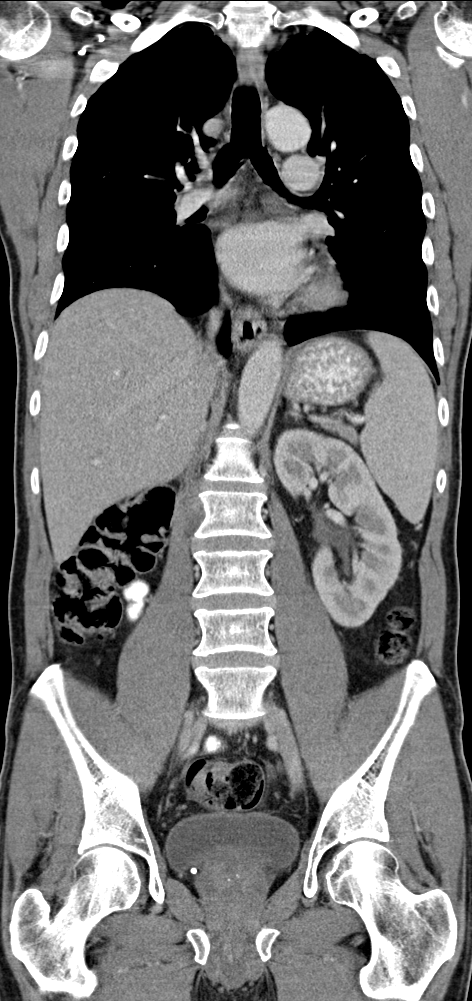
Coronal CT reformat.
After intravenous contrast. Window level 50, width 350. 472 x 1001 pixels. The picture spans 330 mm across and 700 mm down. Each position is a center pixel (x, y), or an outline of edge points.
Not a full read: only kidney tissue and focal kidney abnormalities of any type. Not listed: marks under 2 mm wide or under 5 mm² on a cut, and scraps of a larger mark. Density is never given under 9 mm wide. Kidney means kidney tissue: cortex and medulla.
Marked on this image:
The right renal fossa holds no kidney. Left kidney tissue: outline (290, 429) (306, 429) (328, 438) (341, 440) (350, 446) (360, 456) (368, 471) (370, 472) (371, 477) (376, 484) (378, 491) (395, 521) (395, 525) (397, 527) (398, 540) (400, 542) (402, 551) (400, 574) (398, 576) (397, 581) (378, 606) (372, 617) (361, 627) (354, 629) (346, 628) (332, 619) (320, 598) (314, 583) (314, 579) (312, 577) (312, 563) (315, 555) (318, 550) (326, 546) (331, 550) (333, 554) (335, 568) (338, 571) (341, 580) (346, 584) (349, 584) (353, 579) (354, 560) (355, 557) (358, 557) (361, 554) (362, 551) (362, 540) (355, 527) (354, 517) (345, 514) (336, 507) (331, 500) (329, 496) (329, 482) (332, 478) (332, 476) (326, 468) (317, 469) (314, 467) (313, 476) (308, 479) (304, 491) (298, 497) (292, 496) (283, 487) (275, 469) (275, 449) (281, 434) (284, 431).
No abnormality is recorded in the left kidney on this cut.